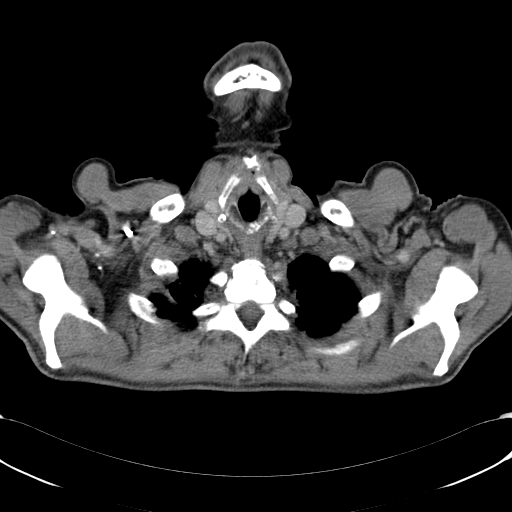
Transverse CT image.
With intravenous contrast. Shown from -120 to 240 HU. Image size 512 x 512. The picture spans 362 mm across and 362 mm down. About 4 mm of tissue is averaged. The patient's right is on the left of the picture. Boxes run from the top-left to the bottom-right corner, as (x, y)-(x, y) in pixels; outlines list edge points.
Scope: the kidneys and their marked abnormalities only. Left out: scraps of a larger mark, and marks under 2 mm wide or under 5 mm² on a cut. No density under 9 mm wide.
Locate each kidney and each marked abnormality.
This slice is roughly 28 cm above the level of the kidneys and shows no kidney.